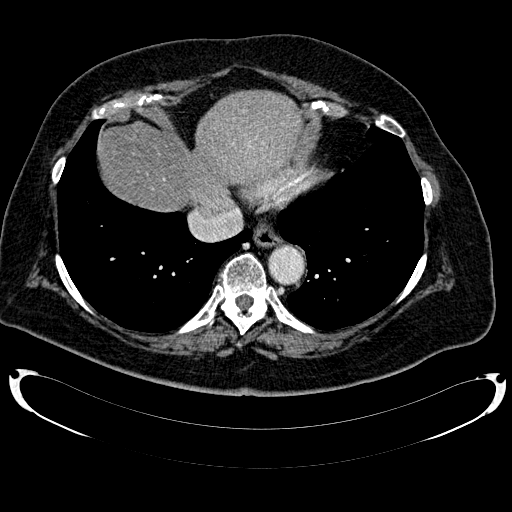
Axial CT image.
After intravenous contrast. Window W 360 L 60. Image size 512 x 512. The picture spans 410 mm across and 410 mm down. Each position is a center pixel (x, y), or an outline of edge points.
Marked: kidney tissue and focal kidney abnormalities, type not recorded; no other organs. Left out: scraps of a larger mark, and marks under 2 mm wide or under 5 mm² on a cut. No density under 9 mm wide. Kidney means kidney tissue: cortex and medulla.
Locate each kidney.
This slice is roughly 10 cm above the level of the kidney and shows no kidney.
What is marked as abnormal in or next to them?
None.